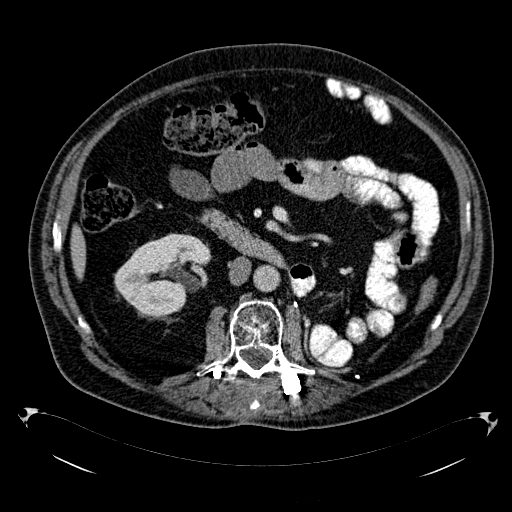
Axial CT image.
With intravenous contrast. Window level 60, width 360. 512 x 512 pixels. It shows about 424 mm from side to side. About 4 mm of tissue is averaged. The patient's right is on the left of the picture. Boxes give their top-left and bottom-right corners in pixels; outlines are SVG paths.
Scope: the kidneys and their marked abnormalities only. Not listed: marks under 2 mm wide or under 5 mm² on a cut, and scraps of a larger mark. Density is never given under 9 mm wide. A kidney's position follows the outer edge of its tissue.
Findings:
Right kidney tissue: outline M170 235H186L198 240L204 245L209 252L208 262L205 265H200L192 262H196V261H183L181 263H177L164 271L155 272L150 274V273V280H168L173 283L183 284L186 288L185 301L179 309L166 314H149L139 311L131 306L118 290L115 284L117 272L130 256L141 246Z, cut through its interpolar region. There is no left kidney.